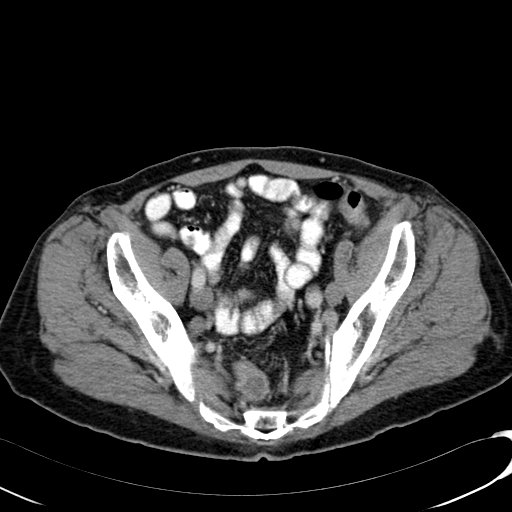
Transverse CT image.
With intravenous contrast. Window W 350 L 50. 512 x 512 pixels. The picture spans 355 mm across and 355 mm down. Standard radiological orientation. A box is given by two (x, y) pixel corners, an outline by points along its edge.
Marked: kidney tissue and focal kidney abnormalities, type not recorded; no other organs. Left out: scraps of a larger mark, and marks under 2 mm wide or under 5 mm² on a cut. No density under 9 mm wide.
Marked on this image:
No kidney is on this slice, which lies roughly 11 cm below the level of the kidneys.